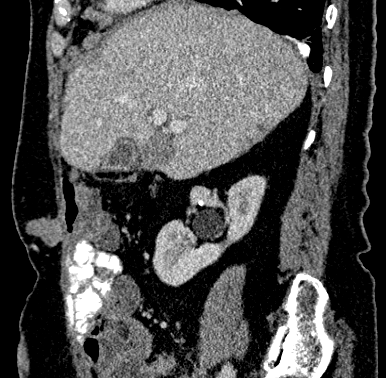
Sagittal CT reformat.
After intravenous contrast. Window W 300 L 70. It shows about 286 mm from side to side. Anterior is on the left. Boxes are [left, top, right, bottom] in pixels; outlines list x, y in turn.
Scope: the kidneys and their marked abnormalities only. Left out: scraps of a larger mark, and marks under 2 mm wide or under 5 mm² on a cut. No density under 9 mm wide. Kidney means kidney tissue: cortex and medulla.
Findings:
The right renal parenchyma is at [151, 173, 268, 288].
No focal abnormality is marked in the right kidney on this image.